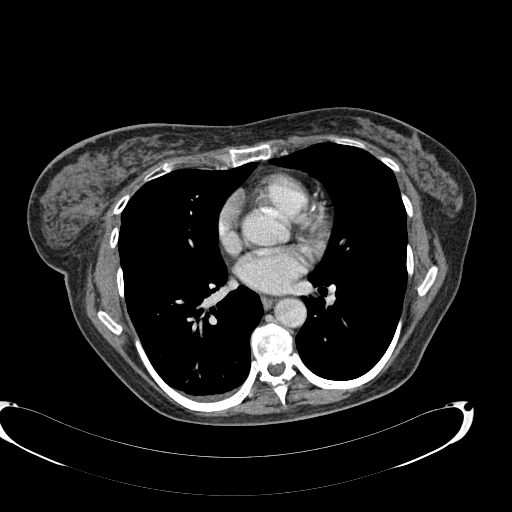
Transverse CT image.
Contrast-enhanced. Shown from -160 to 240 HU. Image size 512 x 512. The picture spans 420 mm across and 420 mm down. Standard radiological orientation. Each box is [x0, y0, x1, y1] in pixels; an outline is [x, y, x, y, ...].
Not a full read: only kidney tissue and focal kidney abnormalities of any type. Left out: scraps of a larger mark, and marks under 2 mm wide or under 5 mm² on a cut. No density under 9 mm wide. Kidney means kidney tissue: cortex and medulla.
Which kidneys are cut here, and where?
No kidney is on this slice, which lies about 11 cm above the level of the kidneys.
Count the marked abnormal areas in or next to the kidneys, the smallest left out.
None.